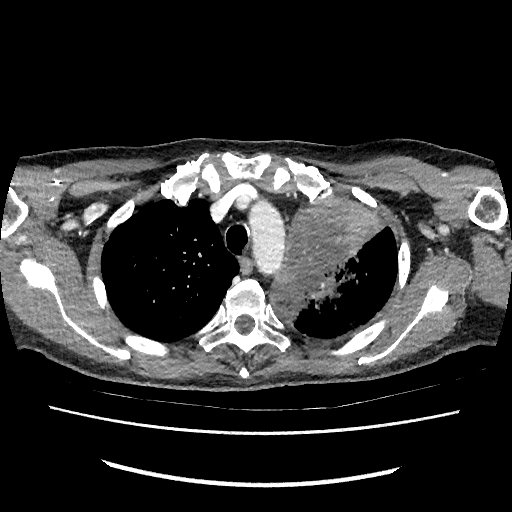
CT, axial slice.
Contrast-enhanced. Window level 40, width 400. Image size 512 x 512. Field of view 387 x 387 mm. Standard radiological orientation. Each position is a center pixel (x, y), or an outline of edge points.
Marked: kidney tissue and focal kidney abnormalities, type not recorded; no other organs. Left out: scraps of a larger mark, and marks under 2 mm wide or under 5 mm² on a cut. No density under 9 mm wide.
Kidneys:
This slice is roughly 22 cm above the level of the kidney and shows no kidney.